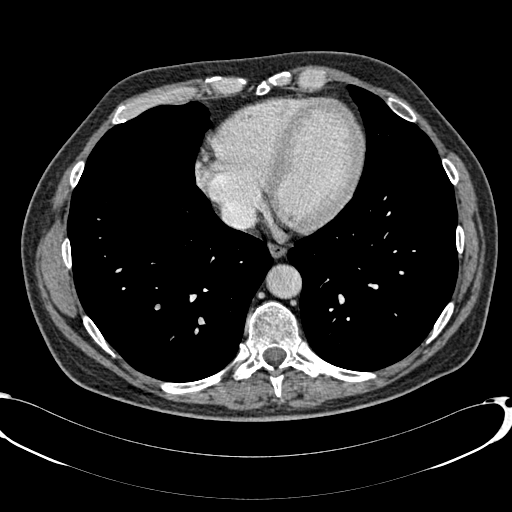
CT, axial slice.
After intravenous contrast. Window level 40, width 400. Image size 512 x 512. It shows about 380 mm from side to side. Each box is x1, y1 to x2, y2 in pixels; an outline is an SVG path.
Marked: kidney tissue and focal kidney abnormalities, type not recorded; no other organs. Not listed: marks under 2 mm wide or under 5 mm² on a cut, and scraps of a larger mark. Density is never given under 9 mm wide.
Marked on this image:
No kidney is on this slice, which lies about 5 cm above the level of the kidneys.